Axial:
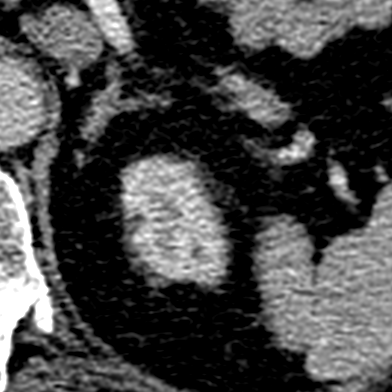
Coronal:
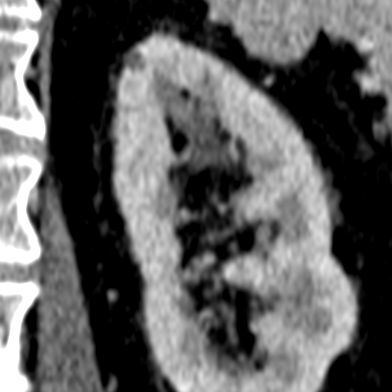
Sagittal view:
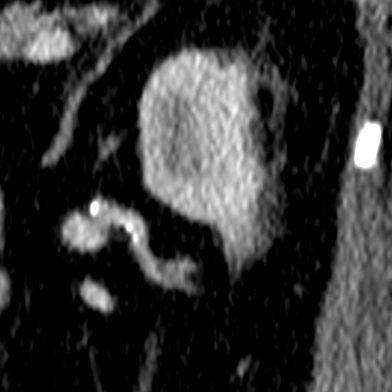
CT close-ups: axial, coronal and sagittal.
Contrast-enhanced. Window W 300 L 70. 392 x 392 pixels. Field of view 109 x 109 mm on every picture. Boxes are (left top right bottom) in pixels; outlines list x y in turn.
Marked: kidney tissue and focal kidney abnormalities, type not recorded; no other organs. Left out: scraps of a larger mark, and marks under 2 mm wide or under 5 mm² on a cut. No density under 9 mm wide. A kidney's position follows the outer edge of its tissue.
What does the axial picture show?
Left kidney tissue: outline (148 160 166 160 181 166 188 166 194 171 200 191 205 194 214 211 215 218 220 220 223 229 226 251 223 255 223 275 219 281 206 284 202 281 191 281 186 278 177 278 172 281 162 278 156 275 155 271 141 260 137 250 132 248 130 234 137 230 144 217 142 214 129 216 126 213 126 204 123 201 123 179 129 167); the slice crosses its upper pole.
7 mm focal lesion of the left kidney, medial part, at (121 212 146 236).
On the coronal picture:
Left kidney tissue: outline (153 31 172 32 181 41 190 43 202 52 211 53 234 73 241 75 261 95 269 97 290 118 298 132 303 136 311 151 315 165 322 174 330 201 335 206 335 235 331 242 331 247 342 271 347 276 348 282 353 287 356 297 356 331 352 343 331 364 326 380 319 391 175 391 173 385 164 379 159 370 155 352 150 348 147 341 144 324 144 281 141 270 134 261 130 250 126 223 122 211 117 206 113 180 113 130 116 115 117 82 124 70 141 66 138 49) (cut off by the picture's edge).
- The left kidney has a focal lesion of 6 mm, medial upper pole, at (121 51 144 71).
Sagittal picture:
Left kidney tissue: outline (189 48 210 53 221 68 226 68 234 61 244 62 248 66 251 75 252 102 255 109 255 145 261 155 263 191 255 210 255 250 245 258 235 260 224 251 219 238 204 221 185 220 179 215 171 214 164 205 156 203 142 180 139 161 140 98 151 76 171 56).
5 mm focal lesion of the left kidney, upper pole, at (213 50 235 71).
Axial (121 212 146 236), coronal (121 51 144 71) and sagittal (213 50 235 71) show the same focal lesion: left kidney, medial upper pole, transverse 6 mm, AP 6 mm, craniocaudal 5 mm.